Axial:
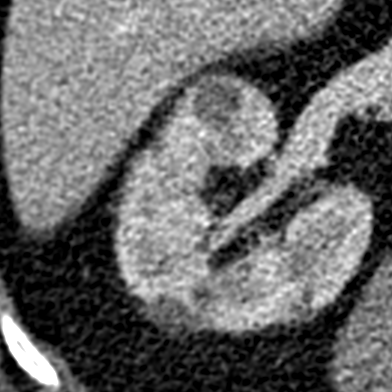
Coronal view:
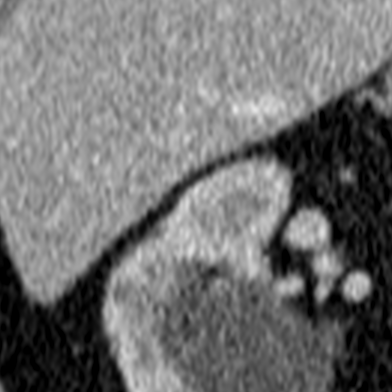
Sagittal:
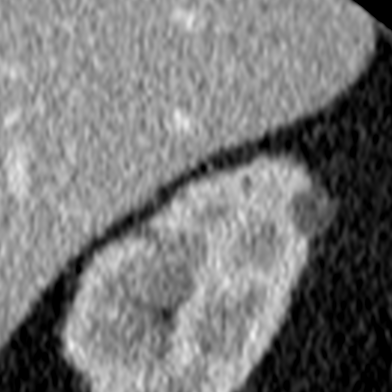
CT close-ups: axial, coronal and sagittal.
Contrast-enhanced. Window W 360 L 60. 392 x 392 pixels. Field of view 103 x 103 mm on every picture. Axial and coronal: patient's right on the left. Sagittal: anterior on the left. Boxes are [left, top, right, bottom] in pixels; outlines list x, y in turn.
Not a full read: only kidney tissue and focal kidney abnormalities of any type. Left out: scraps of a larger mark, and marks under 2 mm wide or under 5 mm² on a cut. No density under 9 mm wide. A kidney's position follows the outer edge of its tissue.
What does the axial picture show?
Right kidney tissue: outline [242, 84, 262, 91, 272, 101, 272, 109, 278, 119, 278, 126, 275, 130, 275, 138, 260, 159, 252, 163, 235, 160, 233, 165, 214, 172, 204, 188, 204, 197, 210, 208, 210, 219, 201, 239, 201, 245, 210, 262, 217, 266, 226, 261, 235, 261, 253, 249, 268, 246, 271, 243, 279, 243, 311, 205, 336, 187, 352, 187, 362, 194, 371, 209, 371, 236, 362, 251, 359, 266, 344, 284, 344, 287, 325, 306, 319, 309, 311, 308, 317, 298, 317, 290, 312, 286, 307, 288, 299, 296, 296, 305, 291, 308, 293, 317, 289, 321, 271, 324, 268, 327, 250, 327, 247, 330, 217, 330, 214, 327, 193, 328, 195, 315, 191, 307, 181, 297, 175, 294, 158, 297, 150, 310, 146, 310, 132, 290, 123, 272, 123, 263, 117, 254, 120, 197, 123, 193, 123, 185, 128, 180, 138, 158, 148, 148, 156, 151, 165, 151, 168, 148, 165, 135, 160, 131, 170, 117, 174, 107, 188, 93, 194, 96, 192, 107, 195, 113, 206, 124, 225, 127, 242, 107, 245, 96, 241, 88], at the level of its middle third.
The right kidney has a focal lesion of 12 x 9 mm, posterolateral part, at [148, 292, 197, 332]; mean about 20 HU, lower than the kidney tissue beside it (about 105 HU).
5 x 5 mm focal lesion of the right kidney, anterolateral part, at [148, 131, 170, 153].
6 x 6 mm focal lesion of the right kidney, at [190, 280, 217, 308].
14 x 13 mm focal lesion of the right kidney, anterior part, at [190, 77, 247, 129]; average density 30 HU, darker than the nearby kidney tissue (about 110 HU).
Focal lesion of the right kidney, posteromedial part, 10 x 6 mm, at [289, 284, 319, 323].
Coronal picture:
Right kidney tissue: outline [252, 160, 274, 168, 288, 184, 281, 214, 269, 236, 269, 262, 272, 281, 255, 278, 243, 283, 227, 284, 217, 275, 199, 273, 157, 302, 154, 306, 158, 331, 168, 350, 169, 357, 176, 366, 180, 379, 192, 391, 129, 391, 119, 362, 122, 352, 119, 339, 107, 334, 103, 326, 105, 293, 117, 269, 134, 253, 141, 240, 158, 239, 165, 235, 169, 213, 179, 199, 196, 183, 229, 166] (cut off by the picture's edge).
Focal lesion of the right kidney, lower third, 6 x 4 mm, at [105, 334, 125, 359].
Right renal focal lesion, at [121, 242, 140, 261]; under 5 mm on this cut.
Focal lesion of the right kidney, lateral part, 6 x 4 mm, at [144, 219, 170, 241].
Right renal focal lesion, outline [198, 273, 219, 275, 224, 282, 229, 284, 241, 283, 254, 278, 261, 278, 273, 284, 312, 325, 335, 377, 334, 391, 191, 391, 180, 380, 174, 363, 168, 357, 167, 349, 156, 326, 154, 304]; cut off by the picture's edge.
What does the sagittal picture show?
Right kidney tissue: outline [260, 163, 289, 166, 306, 182, 307, 185, 289, 201, 289, 203, 293, 225, 310, 238, 311, 243, 304, 253, 298, 277, 286, 299, 274, 334, 239, 388, 235, 391, 87, 391, 74, 369, 63, 331, 75, 293, 95, 255, 116, 239, 157, 237, 158, 236, 151, 231, 151, 218, 191, 183] (cut off by the picture's edge).
- Focal lesion of the right kidney, anterior lower third, 6 x 4 mm, at [83, 317, 103, 340].
- 10 x 4 mm focal lesion of the right kidney, anterior part, outline [143, 223, 148, 223, 152, 230, 155, 233, 158, 234, 159, 237, 155, 239, 127, 239, 122, 237, 125, 233, 131, 232].
- Focal lesion of the right kidney, at [129, 300, 181, 337]; only its edge is cut here.
- Right renal focal lesion, at [242, 179, 256, 194]; seen only at its margin on this cut.
- The right kidney has a focal lesion of 14 x 13 mm, posterior part, at [287, 182, 339, 239].
Axial [148, 131, 170, 153], coronal [144, 219, 170, 241] and sagittal [120, 221, 161, 241] show the same focal lesion: right kidney, anterolateral middle third, transverse 6 mm, AP 10 mm, craniocaudal 5 mm.